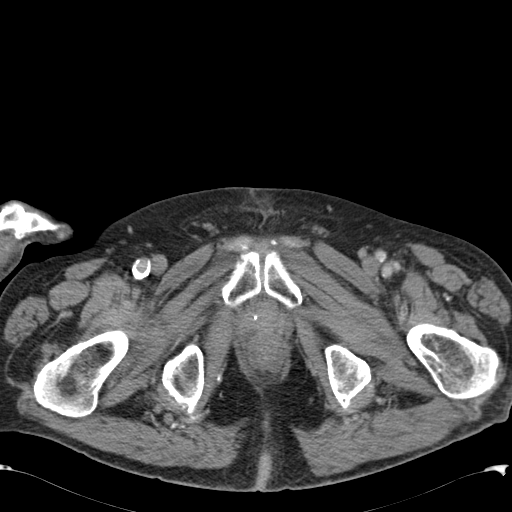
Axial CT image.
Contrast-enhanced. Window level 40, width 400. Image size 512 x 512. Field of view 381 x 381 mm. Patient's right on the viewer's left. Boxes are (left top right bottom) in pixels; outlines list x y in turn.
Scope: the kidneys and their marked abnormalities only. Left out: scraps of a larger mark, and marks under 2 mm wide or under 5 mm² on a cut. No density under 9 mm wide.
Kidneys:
No kidney is on this slice, which lies about 22 cm below the level of the kidneys.